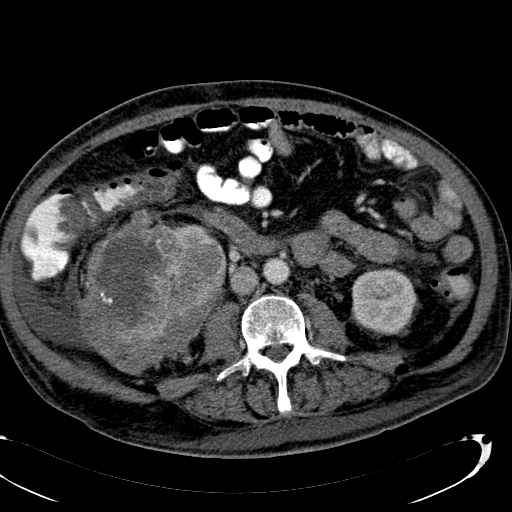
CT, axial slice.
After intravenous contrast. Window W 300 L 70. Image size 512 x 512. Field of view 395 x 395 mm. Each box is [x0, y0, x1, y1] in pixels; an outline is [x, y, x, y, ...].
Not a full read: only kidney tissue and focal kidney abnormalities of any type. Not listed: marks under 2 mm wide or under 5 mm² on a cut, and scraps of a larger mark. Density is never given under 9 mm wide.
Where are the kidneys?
On the right, this cut meets only the focal lesion; it joins the kidney tissue on other slices. Left kidney [351, 268, 418, 336], cut through its lower pole.
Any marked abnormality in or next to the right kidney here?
Yes. The right kidney has a focal lesion of 128 x 110 mm, outline [140, 210, 147, 210, 149, 212, 150, 227, 164, 223, 170, 227, 204, 228, 220, 246, 223, 252, 225, 261, 225, 274, 217, 305, 211, 312, 207, 321, 197, 331, 194, 336, 194, 339, 190, 343, 190, 360, 185, 362, 177, 357, 172, 357, 162, 361, 159, 368, 150, 368, 143, 376, 134, 376, 122, 371, 108, 362, 91, 346, 82, 334, 79, 321, 79, 312, 85, 293, 84, 283, 87, 275, 88, 260, 92, 253, 94, 245, 97, 244, 107, 235, 114, 233, 123, 226, 129, 224, 133, 216]; about 45 HU inside.
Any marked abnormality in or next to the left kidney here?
No. No focal abnormality is marked in the left kidney on this image.